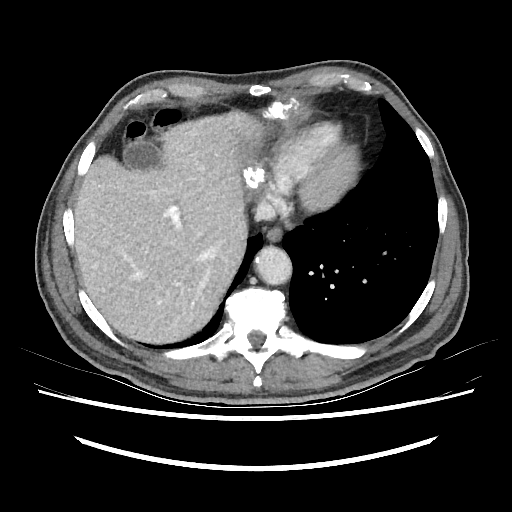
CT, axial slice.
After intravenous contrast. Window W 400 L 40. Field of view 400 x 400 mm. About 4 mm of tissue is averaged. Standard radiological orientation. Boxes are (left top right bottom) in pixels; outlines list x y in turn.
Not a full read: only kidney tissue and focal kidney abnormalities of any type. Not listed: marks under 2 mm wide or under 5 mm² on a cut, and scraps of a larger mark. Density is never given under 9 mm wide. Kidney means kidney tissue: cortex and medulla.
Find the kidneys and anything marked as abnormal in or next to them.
This slice is roughly 5 cm above the level of the kidneys and shows no kidney.